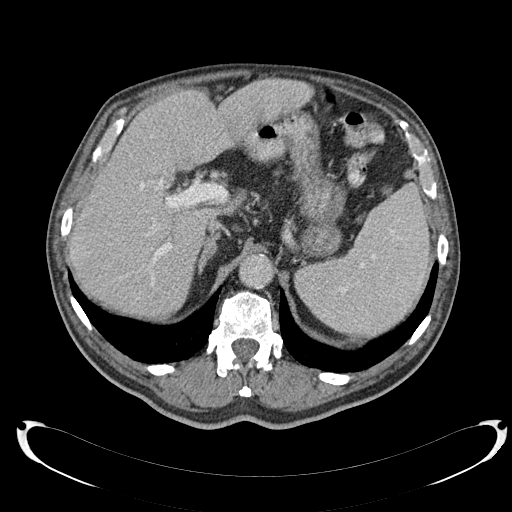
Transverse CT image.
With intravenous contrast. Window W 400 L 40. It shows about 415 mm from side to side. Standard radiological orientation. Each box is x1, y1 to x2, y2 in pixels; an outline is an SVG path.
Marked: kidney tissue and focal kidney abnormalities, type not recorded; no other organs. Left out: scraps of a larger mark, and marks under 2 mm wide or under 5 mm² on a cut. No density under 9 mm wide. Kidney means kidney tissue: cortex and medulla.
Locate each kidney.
This slice is about 3 cm above the level of the kidneys and shows no kidney.
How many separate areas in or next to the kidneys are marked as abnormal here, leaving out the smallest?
None.